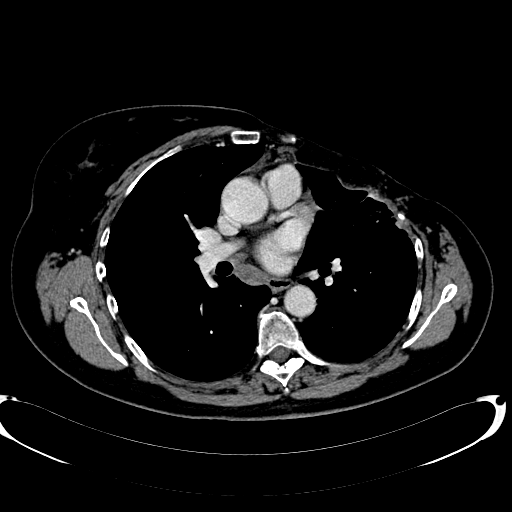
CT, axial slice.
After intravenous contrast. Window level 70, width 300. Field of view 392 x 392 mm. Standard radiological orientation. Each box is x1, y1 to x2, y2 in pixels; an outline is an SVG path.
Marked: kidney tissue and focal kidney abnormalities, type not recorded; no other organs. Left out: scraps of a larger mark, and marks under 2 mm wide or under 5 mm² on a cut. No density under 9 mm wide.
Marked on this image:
The slice lies above the level of the kidneys, by roughly 14 cm; no kidney tissue is cut.